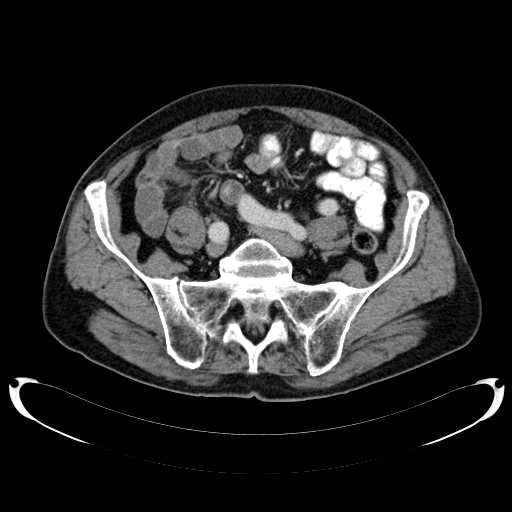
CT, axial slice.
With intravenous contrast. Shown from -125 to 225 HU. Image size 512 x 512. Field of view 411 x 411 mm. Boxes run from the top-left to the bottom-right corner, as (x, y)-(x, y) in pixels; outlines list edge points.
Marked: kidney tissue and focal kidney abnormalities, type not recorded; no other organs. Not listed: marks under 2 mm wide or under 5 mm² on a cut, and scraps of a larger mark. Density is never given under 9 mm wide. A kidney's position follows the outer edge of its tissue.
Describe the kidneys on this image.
This slice is roughly 6 cm below the level of the kidneys and shows no kidney.